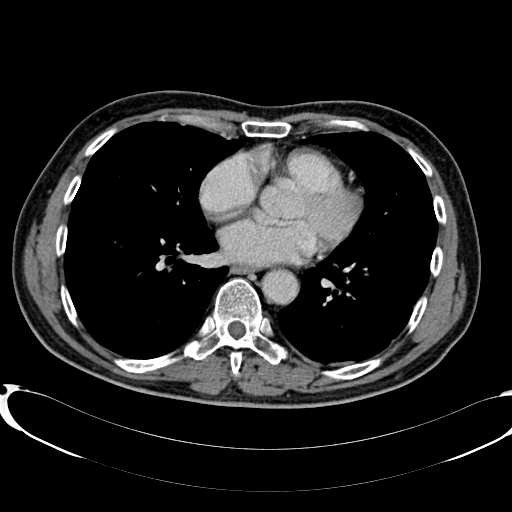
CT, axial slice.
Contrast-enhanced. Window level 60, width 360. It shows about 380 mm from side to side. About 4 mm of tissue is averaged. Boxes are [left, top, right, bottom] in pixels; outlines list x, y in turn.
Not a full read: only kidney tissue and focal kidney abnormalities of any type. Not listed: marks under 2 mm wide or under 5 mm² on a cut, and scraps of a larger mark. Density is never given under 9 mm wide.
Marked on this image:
No kidney is on this slice, which lies about 15 cm above the level of the kidney.